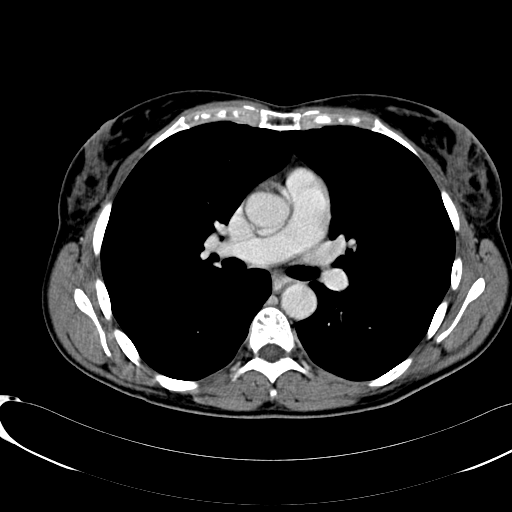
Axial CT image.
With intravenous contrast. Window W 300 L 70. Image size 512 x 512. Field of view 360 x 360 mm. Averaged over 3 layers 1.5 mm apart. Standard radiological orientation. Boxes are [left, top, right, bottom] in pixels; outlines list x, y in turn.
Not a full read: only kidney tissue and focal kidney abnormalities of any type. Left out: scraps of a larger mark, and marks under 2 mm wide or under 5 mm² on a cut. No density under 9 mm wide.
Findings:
No kidney is on this slice, which lies about 12 cm above the level of the kidneys.